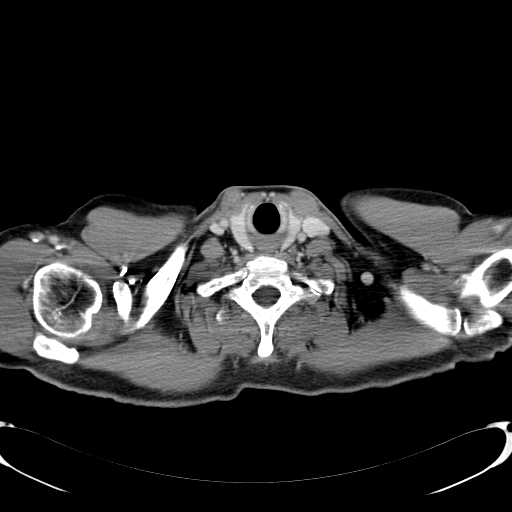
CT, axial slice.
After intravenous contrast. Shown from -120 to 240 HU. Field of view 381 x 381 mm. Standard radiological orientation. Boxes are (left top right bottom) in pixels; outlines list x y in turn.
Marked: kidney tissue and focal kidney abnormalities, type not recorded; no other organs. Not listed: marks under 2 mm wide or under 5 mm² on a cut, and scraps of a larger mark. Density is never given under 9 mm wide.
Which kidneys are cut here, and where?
The slice lies above the level of the kidneys, by roughly 29 cm; no kidney tissue is cut.
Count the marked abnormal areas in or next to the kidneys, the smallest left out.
None.